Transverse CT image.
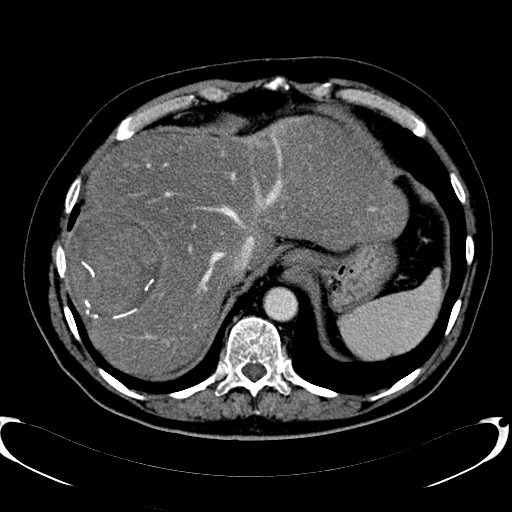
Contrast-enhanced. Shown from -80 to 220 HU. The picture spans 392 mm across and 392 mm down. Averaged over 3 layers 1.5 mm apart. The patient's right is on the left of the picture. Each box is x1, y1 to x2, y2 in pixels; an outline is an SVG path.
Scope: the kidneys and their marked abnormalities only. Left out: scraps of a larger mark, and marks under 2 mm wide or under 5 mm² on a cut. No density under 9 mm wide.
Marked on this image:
This slice is about 3 cm above the level of the kidneys and shows no kidney.